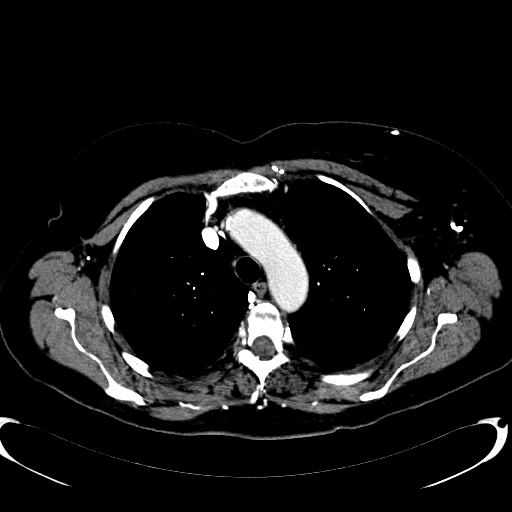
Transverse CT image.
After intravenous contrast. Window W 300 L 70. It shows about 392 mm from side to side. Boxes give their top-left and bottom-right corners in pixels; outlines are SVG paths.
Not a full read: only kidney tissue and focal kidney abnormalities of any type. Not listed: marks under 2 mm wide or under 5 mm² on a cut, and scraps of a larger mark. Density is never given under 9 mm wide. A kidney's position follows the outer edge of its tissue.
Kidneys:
No kidney is on this slice, which lies about 22 cm above the level of the kidneys.